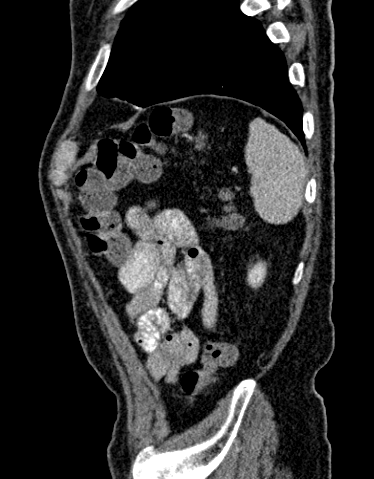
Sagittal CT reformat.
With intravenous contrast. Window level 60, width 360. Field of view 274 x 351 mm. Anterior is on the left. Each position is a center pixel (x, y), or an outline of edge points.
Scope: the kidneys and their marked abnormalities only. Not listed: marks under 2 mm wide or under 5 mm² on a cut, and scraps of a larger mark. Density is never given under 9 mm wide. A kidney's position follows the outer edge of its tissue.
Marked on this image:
Left kidney tissue: outline (256, 262) (266, 262) (268, 269) (268, 273) (266, 275) (266, 280) (262, 283) (262, 285) (259, 288) (255, 286) (248, 285) (248, 271) (255, 266).
No abnormality is recorded in the left kidney on this cut.